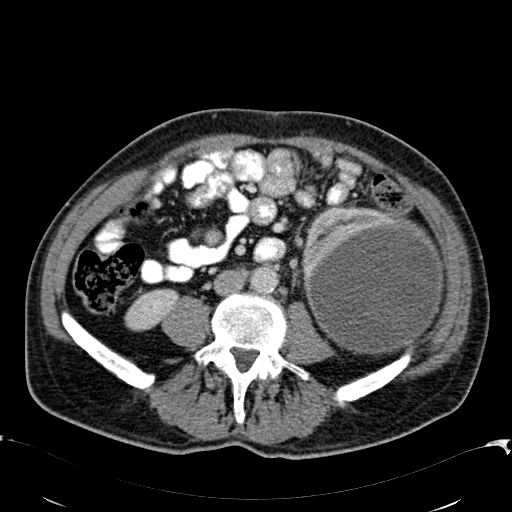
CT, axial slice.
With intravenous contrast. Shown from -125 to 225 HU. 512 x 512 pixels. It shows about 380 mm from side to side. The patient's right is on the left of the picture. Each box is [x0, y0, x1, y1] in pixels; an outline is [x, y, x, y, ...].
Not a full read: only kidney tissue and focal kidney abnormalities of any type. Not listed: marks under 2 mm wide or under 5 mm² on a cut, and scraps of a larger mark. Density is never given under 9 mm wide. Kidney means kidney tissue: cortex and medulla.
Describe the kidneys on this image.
Right kidney tissue: outline [156, 290, 169, 290, 175, 293, 177, 295, 177, 299, 173, 306, 160, 321, 151, 327, 145, 330, 136, 330, 130, 328, 126, 323, 126, 318, 129, 310, 133, 306, 135, 301, 145, 293], cut through its lower pole. Left kidney tissue: outline [338, 209, 353, 209, 376, 212, 393, 217, 395, 219, 393, 219, 395, 220, 392, 223, 365, 228, 352, 234, 345, 240, 335, 245, 317, 263, 307, 278, 305, 282, 304, 269, 306, 264, 307, 240, 310, 231, 324, 213].
108 by 95 mm lesion of the left kidney, outline [396, 221, 410, 221, 421, 229, 425, 230, 433, 241, 438, 252, 442, 270, 442, 299, 441, 306, 434, 322, 420, 339, 408, 346, 397, 350, 383, 353, 362, 353, 347, 350, 337, 346, 330, 342, 324, 335, 311, 312, 306, 297, 307, 277, 317, 262, 334, 245, 344, 240, 351, 234, 364, 228]; attenuation near 20 HU, near water density.
The right kidney shows no marked lesion here.